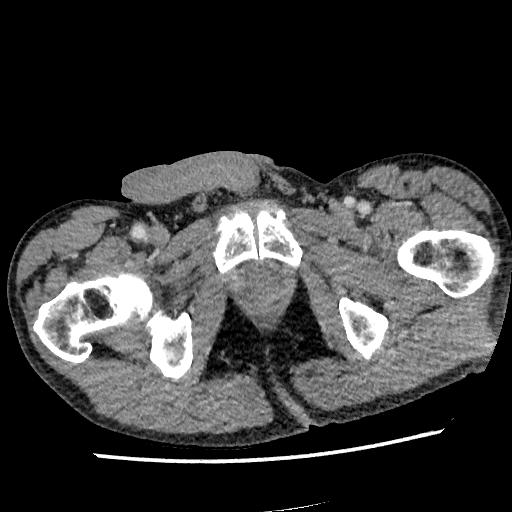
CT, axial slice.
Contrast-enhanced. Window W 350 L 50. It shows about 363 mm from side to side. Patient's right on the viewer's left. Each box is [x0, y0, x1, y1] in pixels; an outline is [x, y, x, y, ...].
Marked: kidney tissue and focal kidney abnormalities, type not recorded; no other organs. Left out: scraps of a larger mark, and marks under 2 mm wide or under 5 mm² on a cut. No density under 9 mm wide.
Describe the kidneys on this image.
The slice lies below the level of the kidneys, by about 18 cm; no kidney tissue is cut.